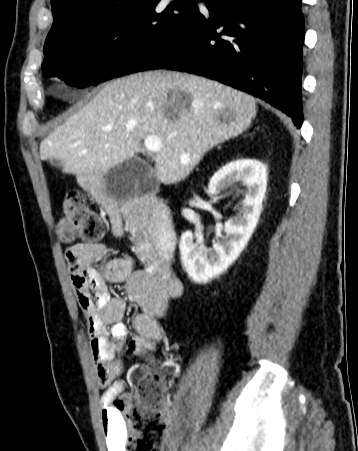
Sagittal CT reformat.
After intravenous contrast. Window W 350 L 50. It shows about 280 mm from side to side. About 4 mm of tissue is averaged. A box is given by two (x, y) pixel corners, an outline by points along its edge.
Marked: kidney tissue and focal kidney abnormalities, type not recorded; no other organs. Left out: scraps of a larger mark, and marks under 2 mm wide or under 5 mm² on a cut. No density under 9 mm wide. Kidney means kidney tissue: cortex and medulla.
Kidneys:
Right kidney tissue: outline (241, 158) (257, 159) (265, 165) (267, 171) (267, 189) (258, 224) (245, 249) (227, 271) (207, 283) (195, 283) (191, 280) (182, 264) (180, 251) (181, 236) (184, 232) (190, 231) (192, 233) (194, 241) (200, 242) (206, 247) (210, 247) (214, 241) (217, 242) (221, 238) (226, 230) (227, 221) (236, 213) (237, 206) (241, 203) (245, 196) (245, 187) (240, 182) (238, 182) (233, 184) (231, 187) (222, 190) (217, 195) (211, 195) (208, 191) (208, 185) (214, 174) (219, 169) (233, 160).